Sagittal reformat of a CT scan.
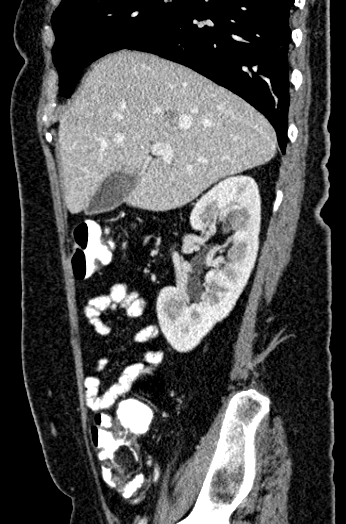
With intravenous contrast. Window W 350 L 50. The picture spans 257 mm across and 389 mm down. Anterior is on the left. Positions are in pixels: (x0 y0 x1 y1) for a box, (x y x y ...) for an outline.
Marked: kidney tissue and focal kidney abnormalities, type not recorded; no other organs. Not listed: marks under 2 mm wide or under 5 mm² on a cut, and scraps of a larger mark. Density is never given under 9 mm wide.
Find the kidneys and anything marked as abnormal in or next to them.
Right kidney tissue: outline (241 175 250 176 256 182 259 187 259 193 261 196 262 217 260 228 260 243 258 246 254 269 249 277 244 291 226 319 216 324 211 329 211 332 205 336 191 350 181 352 172 349 170 348 166 337 163 334 157 322 157 311 155 303 160 291 165 286 172 286 185 294 190 304 195 305 203 302 206 298 206 287 209 273 213 268 226 265 229 262 230 246 234 237 234 233 229 226 231 221 222 216 219 216 217 218 219 222 216 226 216 230 213 232 193 231 189 217 195 203 207 191 224 179).
No abnormality is recorded in the right kidney on this cut.